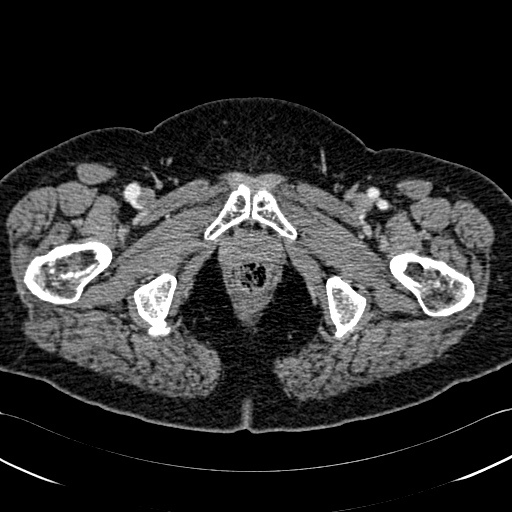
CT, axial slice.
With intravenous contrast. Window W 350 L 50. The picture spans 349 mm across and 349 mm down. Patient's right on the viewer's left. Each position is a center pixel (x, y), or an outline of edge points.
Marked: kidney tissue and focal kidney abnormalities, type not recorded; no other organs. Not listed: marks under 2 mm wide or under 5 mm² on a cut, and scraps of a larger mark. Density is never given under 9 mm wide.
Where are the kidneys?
The slice lies below the level of the kidneys, by roughly 19 cm; no kidney tissue is cut.
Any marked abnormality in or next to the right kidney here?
No.
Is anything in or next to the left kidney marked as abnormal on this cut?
No.